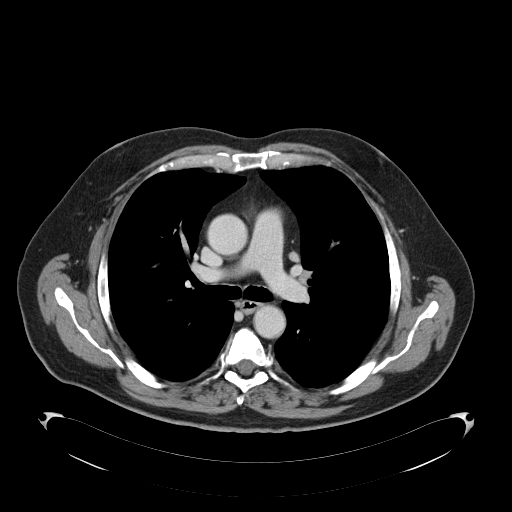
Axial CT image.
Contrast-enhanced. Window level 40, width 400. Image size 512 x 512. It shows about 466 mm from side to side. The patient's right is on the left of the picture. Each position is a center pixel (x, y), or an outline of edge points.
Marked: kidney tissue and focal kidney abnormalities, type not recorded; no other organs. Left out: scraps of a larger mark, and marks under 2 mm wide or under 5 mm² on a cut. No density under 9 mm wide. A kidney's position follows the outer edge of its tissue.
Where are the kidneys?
This slice is roughly 20 cm above the level of the kidneys and shows no kidney.
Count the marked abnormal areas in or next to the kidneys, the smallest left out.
None.